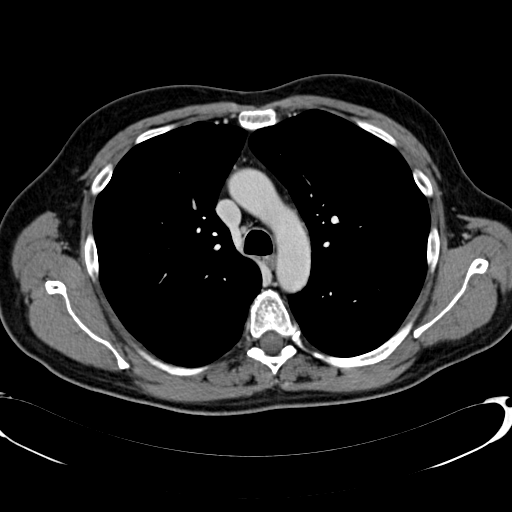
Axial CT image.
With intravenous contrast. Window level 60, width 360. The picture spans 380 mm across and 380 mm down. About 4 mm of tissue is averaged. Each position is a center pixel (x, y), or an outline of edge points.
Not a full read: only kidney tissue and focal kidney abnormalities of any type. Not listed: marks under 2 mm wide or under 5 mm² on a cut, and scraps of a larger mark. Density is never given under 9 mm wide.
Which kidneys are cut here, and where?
This slice is about 16 cm above the level of the kidneys and shows no kidney.
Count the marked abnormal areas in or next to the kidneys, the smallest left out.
None.